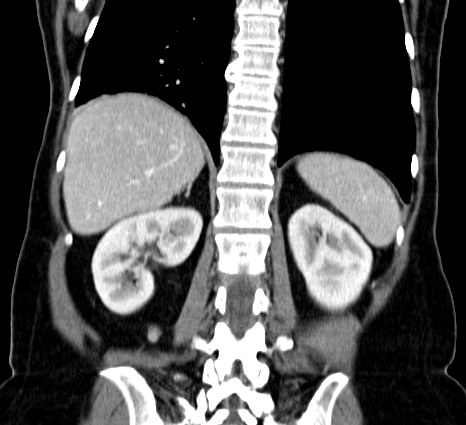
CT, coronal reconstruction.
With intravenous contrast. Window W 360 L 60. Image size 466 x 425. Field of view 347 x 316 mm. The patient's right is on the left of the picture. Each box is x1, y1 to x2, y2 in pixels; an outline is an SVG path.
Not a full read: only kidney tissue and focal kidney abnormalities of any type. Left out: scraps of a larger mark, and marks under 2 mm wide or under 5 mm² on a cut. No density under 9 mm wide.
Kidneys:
Right kidney tissue: x1=89 y1=208 x2=205 y2=316. The left renal parenchyma is at x1=286 y1=202 x2=374 y2=311.
No abnormality is recorded in either kidney on this cut.